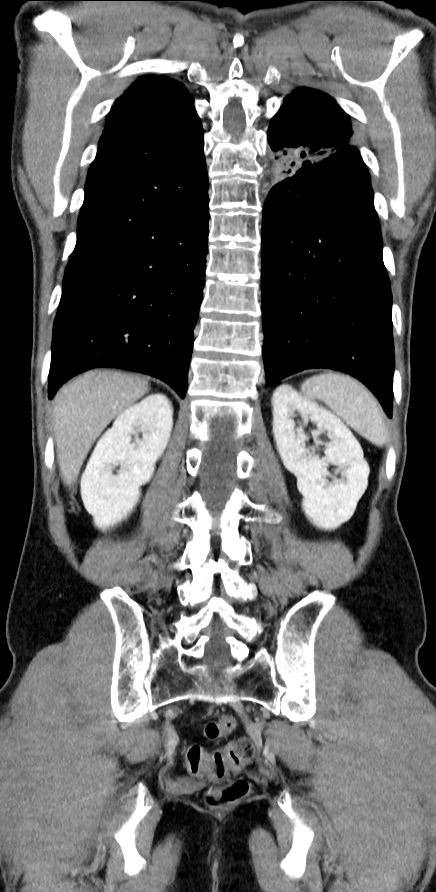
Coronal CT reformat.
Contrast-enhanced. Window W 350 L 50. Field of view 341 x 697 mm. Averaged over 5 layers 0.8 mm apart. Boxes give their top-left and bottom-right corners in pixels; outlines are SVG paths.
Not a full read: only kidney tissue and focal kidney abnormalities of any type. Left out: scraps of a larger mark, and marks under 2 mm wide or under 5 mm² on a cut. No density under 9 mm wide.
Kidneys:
Right kidney x1=79 y1=391 x2=175 y2=531. Left kidney tissue: x1=271 y1=382 x2=372 y2=531.
No focal abnormality is marked in either kidney on this image.